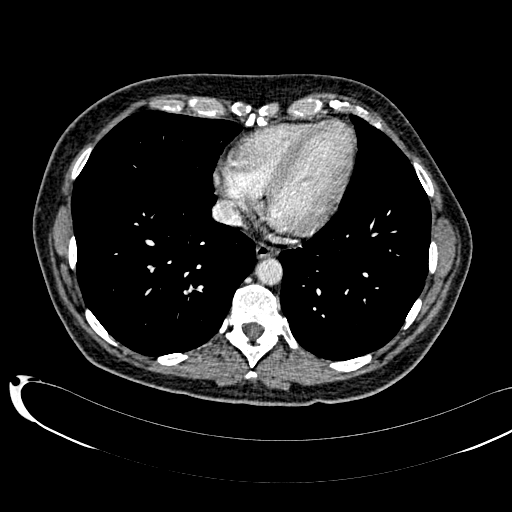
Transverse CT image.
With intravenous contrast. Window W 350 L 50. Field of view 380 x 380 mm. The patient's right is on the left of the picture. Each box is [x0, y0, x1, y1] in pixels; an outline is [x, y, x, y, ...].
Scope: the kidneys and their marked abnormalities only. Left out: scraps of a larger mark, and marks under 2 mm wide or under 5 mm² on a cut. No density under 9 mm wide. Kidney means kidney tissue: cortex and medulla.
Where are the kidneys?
This slice is roughly 6 cm above the level of the kidneys and shows no kidney.
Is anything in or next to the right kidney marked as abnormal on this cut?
No.
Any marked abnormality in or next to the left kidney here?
No.